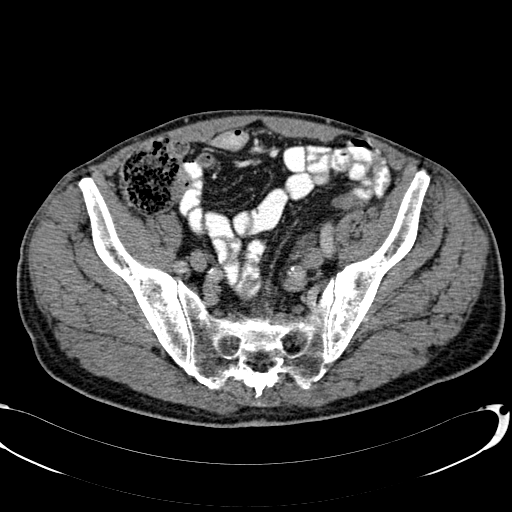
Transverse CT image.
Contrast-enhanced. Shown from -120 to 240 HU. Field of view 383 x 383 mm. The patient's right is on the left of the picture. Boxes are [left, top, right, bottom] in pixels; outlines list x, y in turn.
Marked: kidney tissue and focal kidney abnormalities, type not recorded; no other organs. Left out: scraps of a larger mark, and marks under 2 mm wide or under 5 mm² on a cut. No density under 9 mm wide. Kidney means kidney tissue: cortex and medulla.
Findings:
This slice is roughly 4 cm below the level of the kidneys and shows no kidney.